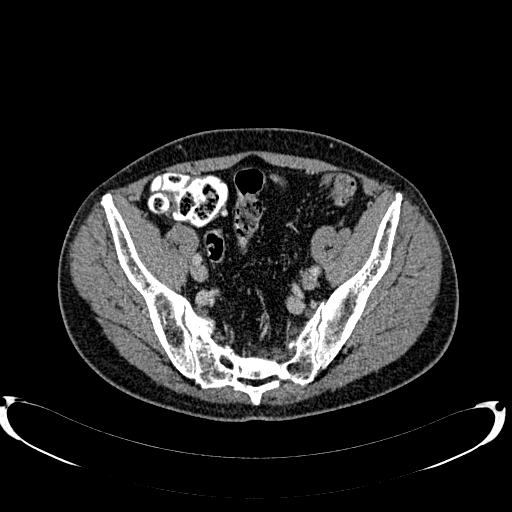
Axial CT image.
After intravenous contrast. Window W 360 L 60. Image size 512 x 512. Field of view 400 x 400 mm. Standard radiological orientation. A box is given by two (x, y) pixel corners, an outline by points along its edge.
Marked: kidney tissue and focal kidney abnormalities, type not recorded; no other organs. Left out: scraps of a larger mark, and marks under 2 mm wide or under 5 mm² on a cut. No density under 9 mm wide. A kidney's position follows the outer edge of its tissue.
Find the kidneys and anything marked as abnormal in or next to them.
No kidney is on this slice, which lies roughly 10 cm below the level of the kidneys.